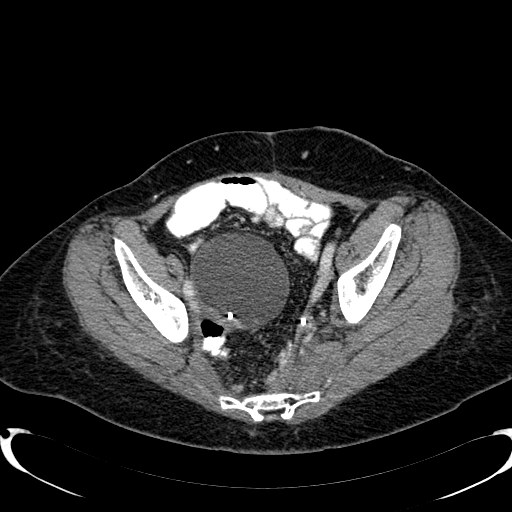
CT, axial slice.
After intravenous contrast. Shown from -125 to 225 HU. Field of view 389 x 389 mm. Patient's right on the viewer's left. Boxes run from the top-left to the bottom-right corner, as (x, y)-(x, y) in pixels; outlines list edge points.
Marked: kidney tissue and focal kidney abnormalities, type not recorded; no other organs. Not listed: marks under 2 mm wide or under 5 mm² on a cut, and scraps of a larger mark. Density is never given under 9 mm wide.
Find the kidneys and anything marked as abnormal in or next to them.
The slice lies below the level of the kidneys, by about 13 cm; no kidney tissue is cut.